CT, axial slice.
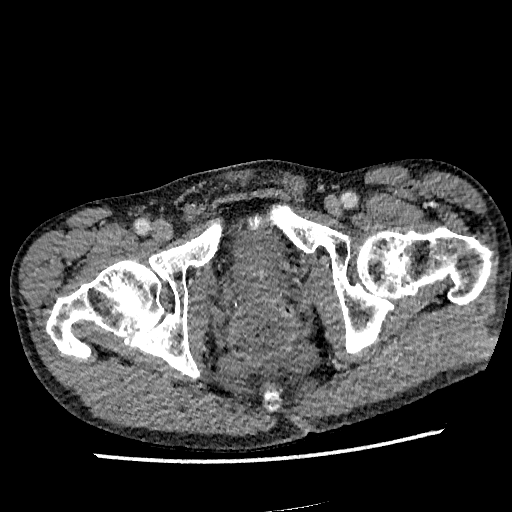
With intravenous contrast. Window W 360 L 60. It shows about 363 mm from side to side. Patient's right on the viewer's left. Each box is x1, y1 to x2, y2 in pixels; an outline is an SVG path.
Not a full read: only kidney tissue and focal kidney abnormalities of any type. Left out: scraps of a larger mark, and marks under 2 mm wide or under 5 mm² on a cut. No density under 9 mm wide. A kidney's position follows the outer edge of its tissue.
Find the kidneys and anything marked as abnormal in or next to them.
This slice is about 16 cm below the level of the kidneys and shows no kidney.